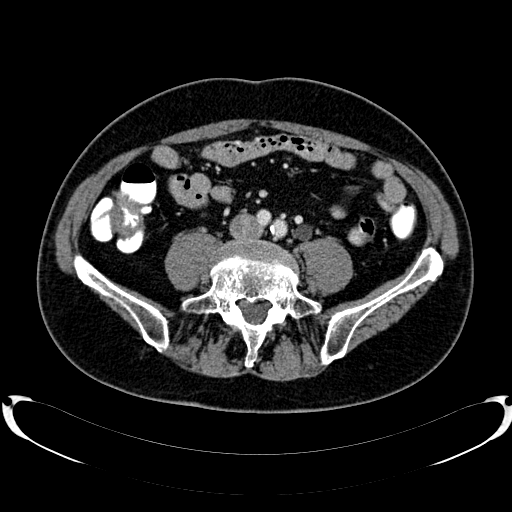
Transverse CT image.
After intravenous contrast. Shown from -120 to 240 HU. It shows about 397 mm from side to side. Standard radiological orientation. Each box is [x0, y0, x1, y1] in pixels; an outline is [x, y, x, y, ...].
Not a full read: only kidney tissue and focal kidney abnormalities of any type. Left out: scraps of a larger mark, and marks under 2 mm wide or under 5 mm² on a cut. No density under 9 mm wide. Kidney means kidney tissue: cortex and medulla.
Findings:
The slice lies below the level of the kidneys, by less than 3 cm; no kidney tissue is cut.